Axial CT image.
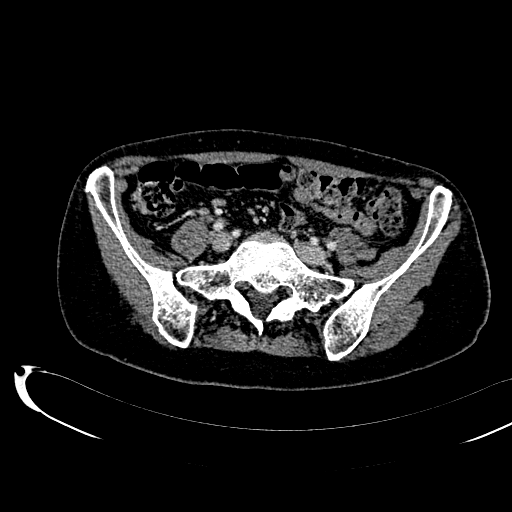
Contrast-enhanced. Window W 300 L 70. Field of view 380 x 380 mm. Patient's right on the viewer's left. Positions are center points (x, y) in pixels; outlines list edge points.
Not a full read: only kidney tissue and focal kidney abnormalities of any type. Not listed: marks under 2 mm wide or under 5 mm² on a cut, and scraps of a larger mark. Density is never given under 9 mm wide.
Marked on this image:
This slice is about 9 cm below the level of the kidneys and shows no kidney.